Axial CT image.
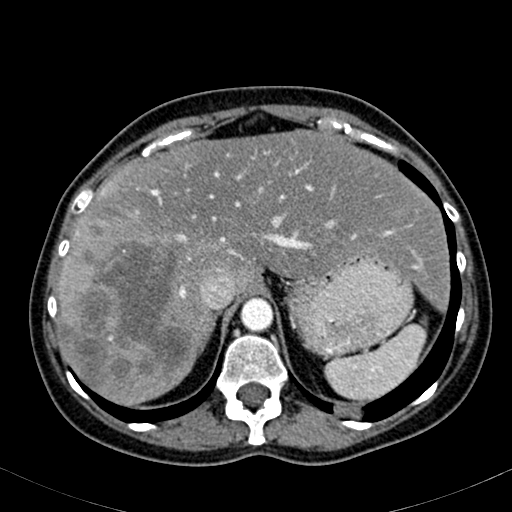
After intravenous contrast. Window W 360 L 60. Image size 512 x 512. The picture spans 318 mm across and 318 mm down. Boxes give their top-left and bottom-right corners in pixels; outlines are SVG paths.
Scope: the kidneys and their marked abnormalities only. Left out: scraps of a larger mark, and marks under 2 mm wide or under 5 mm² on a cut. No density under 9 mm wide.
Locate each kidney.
This slice is less than 3 cm above the level of the kidneys and shows no kidney.
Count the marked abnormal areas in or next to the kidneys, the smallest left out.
None.